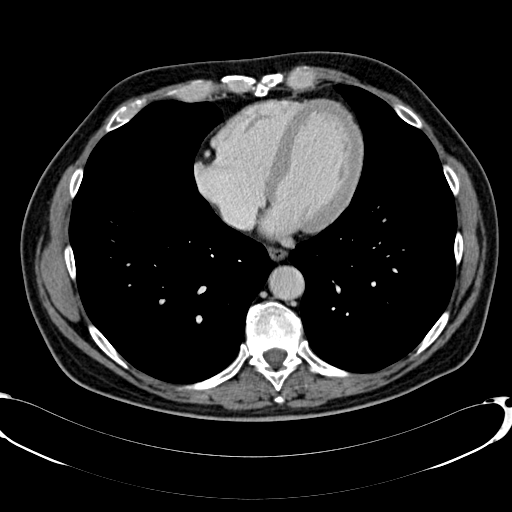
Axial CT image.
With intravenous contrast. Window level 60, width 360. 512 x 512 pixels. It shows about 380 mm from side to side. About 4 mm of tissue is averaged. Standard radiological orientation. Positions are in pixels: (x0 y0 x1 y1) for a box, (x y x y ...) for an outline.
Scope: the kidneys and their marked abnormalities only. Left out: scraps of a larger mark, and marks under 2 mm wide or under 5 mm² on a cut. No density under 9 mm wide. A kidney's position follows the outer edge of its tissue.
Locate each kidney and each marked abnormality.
No kidney is on this slice, which lies roughly 6 cm above the level of the kidneys.